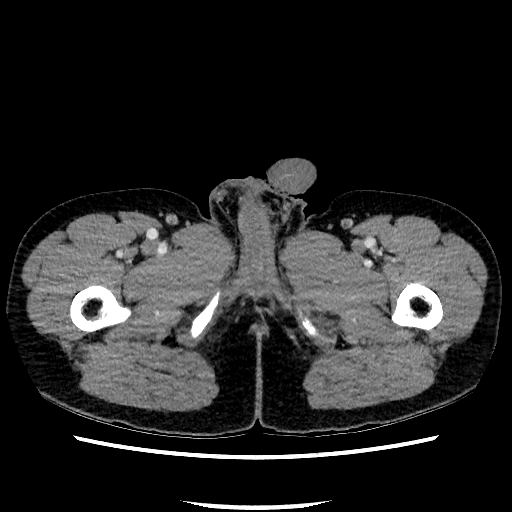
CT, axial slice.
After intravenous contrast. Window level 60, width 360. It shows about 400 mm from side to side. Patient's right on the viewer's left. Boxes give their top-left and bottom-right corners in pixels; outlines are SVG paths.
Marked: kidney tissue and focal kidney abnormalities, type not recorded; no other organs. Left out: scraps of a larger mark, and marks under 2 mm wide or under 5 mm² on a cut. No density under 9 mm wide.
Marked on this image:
No kidney is on this slice, which lies roughly 27 cm below the level of the kidneys.